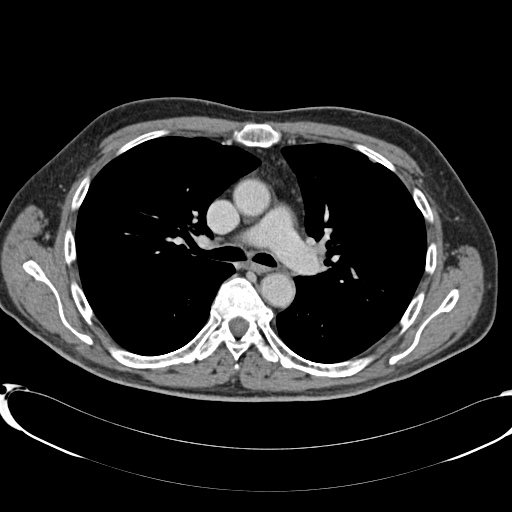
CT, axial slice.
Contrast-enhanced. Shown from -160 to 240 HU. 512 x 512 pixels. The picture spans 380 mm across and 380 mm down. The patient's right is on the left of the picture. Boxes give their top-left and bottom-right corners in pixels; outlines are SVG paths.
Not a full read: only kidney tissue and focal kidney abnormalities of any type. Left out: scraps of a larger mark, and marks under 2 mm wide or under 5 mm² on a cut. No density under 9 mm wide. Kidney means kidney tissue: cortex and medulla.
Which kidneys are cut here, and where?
This slice is about 21 cm above the level of the kidney and shows no kidney.
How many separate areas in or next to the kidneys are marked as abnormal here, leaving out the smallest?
None.